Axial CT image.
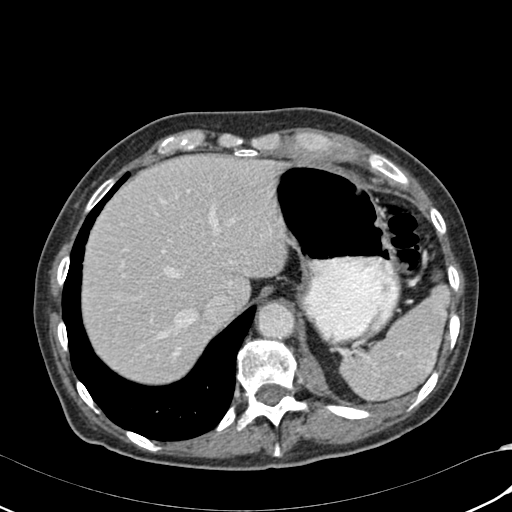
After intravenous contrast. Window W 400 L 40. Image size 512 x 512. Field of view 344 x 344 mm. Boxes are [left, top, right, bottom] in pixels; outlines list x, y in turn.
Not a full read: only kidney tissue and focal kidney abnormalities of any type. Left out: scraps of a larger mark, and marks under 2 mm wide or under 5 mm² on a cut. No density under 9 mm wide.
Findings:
This slice is about 3 cm above the level of the kidneys and shows no kidney.